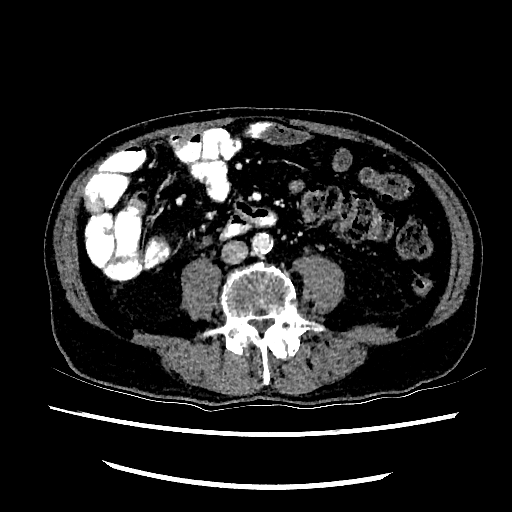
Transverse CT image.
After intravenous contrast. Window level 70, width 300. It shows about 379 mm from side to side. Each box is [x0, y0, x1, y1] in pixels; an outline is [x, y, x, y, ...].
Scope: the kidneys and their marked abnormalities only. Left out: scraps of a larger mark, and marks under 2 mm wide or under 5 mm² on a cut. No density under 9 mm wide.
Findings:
No kidney is on this slice, which lies less than 3 cm below the level of the kidneys.